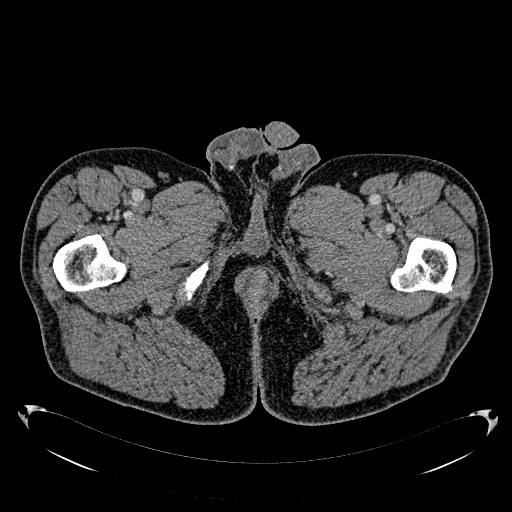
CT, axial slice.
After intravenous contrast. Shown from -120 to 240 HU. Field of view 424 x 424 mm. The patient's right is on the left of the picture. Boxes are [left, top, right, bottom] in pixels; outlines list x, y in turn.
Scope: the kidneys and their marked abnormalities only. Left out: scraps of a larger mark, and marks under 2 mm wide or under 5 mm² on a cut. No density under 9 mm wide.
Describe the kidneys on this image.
The slice lies below the level of the kidney, by roughly 26 cm; no kidney tissue is cut.